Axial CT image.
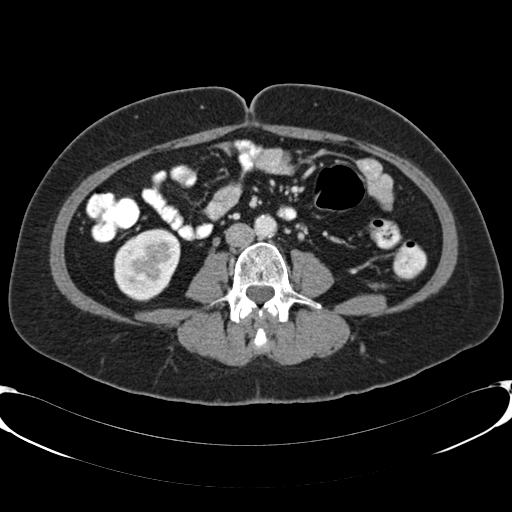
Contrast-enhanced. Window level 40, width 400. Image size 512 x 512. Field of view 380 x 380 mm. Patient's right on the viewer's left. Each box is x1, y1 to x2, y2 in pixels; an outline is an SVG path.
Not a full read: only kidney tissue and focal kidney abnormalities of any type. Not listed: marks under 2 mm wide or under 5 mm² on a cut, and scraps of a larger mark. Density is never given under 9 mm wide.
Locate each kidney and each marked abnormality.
The right renal parenchyma is at x1=112 y1=227 x2=182 y2=304, at the level of its lower pole. No left kidney on this image.
No lesion is recorded in the right kidney on this cut.